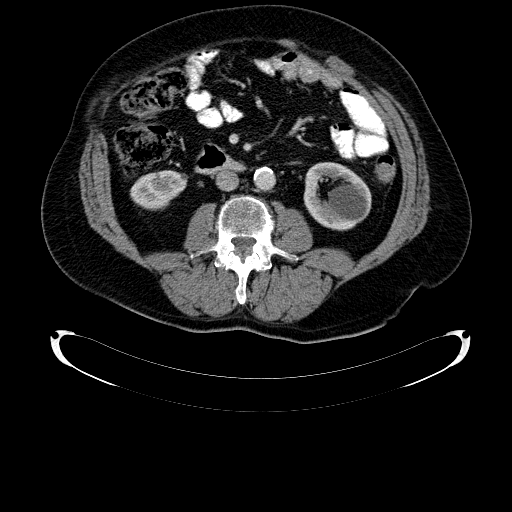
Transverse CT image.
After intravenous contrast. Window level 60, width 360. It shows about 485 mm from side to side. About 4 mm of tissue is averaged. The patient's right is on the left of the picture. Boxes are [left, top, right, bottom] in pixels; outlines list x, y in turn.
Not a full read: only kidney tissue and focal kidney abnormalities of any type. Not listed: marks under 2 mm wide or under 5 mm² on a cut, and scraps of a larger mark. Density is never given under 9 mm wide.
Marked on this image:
The right renal parenchyma is at [129, 168, 189, 212], cut through its lower pole. Left kidney tissue: [302, 160, 374, 232].
Lesion of the right kidney, at [154, 171, 160, 177]; smaller than 5 mm in this plane.
8 x 6 mm lesion of the right kidney, medial part, at [180, 172, 189, 181].
Lesion of the left kidney, lateral part, 40 x 37 mm, outline [343, 183, 352, 186, 356, 184, 361, 185, 366, 191, 368, 201, 365, 214, 362, 217, 350, 222, 344, 221, 339, 214, 333, 210, 328, 201, 328, 192, 341, 185, 341, 186]; attenuation near 15 HU, hypodense to the adjacent parenchyma (80 HU).